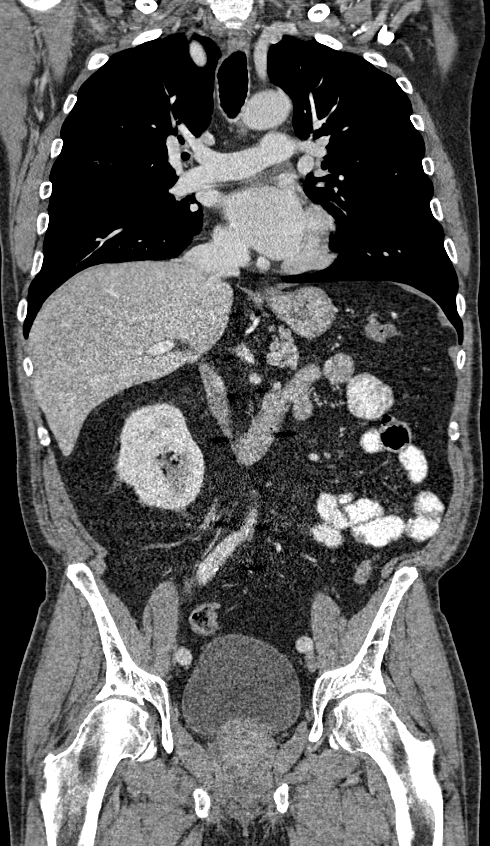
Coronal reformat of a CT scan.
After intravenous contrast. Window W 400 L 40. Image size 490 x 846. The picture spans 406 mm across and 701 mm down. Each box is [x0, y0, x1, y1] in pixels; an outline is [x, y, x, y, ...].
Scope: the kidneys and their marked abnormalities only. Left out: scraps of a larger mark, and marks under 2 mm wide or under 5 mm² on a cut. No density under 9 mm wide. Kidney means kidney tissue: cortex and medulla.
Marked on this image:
The right renal parenchyma is at [117, 402, 206, 513]. The left kidney is not seen on this cut.
No focal abnormality is marked in the right kidney on this image.